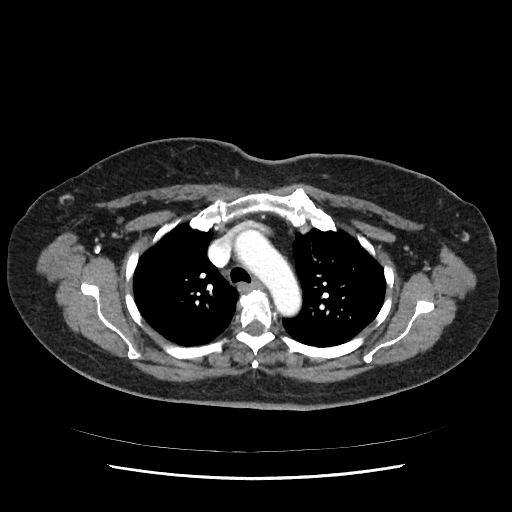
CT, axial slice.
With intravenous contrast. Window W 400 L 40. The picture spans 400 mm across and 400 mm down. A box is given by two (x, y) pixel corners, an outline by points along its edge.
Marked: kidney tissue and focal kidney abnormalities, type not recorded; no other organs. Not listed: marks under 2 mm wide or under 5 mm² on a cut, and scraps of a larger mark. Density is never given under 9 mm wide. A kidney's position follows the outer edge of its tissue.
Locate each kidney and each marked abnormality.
No kidney is on this slice, which lies about 16 cm above the level of the kidneys.